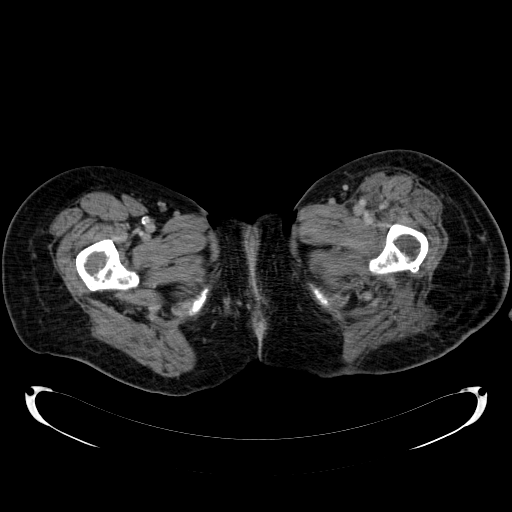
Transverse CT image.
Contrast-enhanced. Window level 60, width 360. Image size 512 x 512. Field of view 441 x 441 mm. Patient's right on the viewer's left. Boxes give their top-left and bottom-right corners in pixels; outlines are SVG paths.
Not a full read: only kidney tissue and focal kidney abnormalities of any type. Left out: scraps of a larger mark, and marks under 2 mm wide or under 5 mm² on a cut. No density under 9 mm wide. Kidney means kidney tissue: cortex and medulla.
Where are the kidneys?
The slice lies below the level of the kidneys, by about 18 cm; no kidney tissue is cut.
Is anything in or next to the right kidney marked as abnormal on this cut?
No.
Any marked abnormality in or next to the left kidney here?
No.